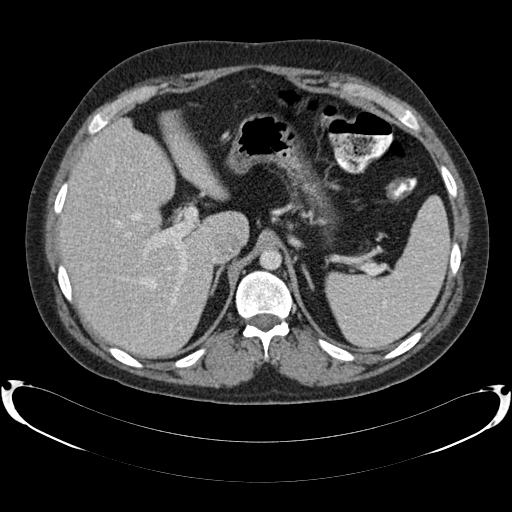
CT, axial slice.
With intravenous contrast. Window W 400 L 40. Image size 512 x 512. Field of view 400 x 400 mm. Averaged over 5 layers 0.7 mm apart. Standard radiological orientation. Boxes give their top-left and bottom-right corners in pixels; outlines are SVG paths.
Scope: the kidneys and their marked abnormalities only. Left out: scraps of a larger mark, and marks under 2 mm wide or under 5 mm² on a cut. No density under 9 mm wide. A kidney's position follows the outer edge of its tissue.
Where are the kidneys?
No kidney is on this slice, which lies about 3 cm above the level of the kidneys.
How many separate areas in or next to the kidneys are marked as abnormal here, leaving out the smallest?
None.